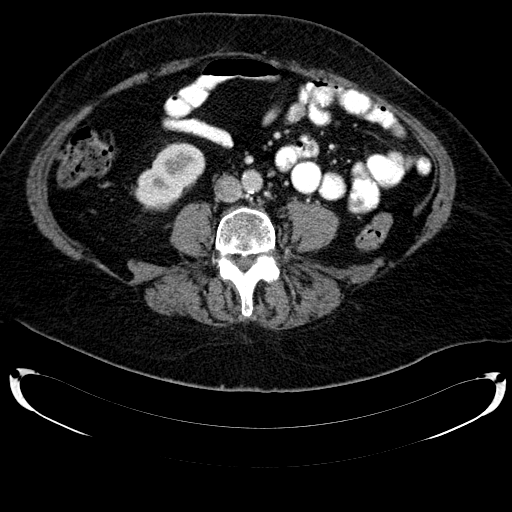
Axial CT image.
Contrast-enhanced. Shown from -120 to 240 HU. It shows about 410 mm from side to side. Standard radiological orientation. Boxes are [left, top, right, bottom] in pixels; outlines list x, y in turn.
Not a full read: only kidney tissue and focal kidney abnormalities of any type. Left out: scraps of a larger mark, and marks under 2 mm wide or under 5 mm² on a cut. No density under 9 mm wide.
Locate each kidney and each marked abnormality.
Right kidney tissue: outline [170, 144, 188, 144, 188, 146, 192, 146, 195, 148, 202, 154, 205, 163, 204, 168, 202, 172, 190, 184, 186, 185, 181, 189, 180, 193, 175, 200, 165, 206, 145, 207, 151, 205, 143, 202, 139, 198, 136, 190, 138, 187, 138, 179, 152, 169, 154, 161, 168, 147, 167, 146, 172, 145]. No left kidney on this image.
No focal abnormality is marked in the right kidney on this image.